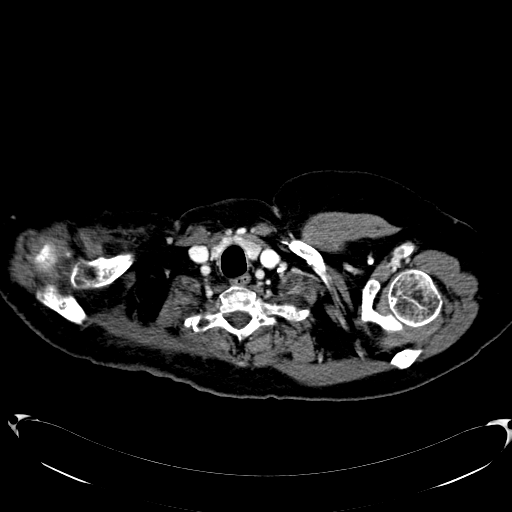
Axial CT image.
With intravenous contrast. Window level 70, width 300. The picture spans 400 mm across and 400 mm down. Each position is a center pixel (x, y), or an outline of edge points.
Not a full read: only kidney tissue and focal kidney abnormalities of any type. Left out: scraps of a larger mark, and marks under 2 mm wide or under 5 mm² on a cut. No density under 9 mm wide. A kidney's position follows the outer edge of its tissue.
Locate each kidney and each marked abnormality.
The slice lies above the level of the kidneys, by about 26 cm; no kidney tissue is cut.